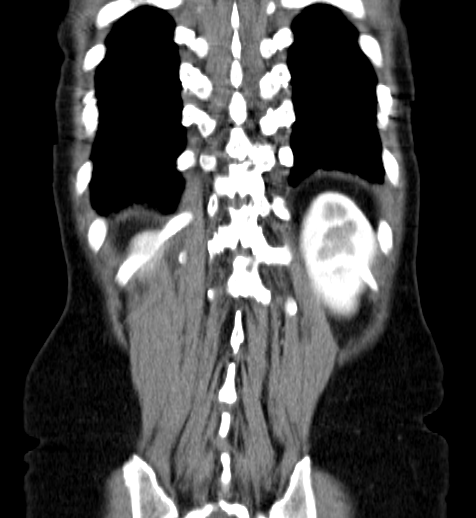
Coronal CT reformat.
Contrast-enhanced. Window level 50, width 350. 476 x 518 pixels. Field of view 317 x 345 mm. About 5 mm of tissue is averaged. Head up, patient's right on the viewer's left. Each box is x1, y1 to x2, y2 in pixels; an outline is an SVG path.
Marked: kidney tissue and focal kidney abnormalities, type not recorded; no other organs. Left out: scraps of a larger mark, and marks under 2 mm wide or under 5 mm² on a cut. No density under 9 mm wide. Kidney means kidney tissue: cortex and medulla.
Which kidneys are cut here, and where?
Right kidney tissue: x1=131 y1=232 x2=158 y2=254. Left kidney x1=300 y1=190 x2=375 y2=315.
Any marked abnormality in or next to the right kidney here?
No. No focal lesion is recorded in the right kidney on this cut.
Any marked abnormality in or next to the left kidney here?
No. No focal lesion is recorded in the left kidney on this cut.